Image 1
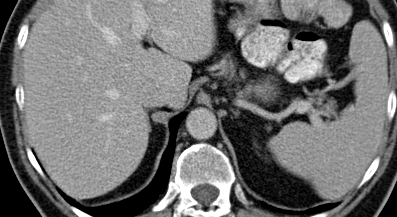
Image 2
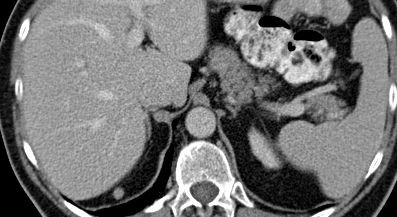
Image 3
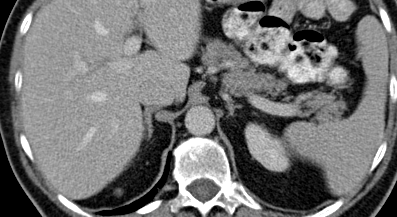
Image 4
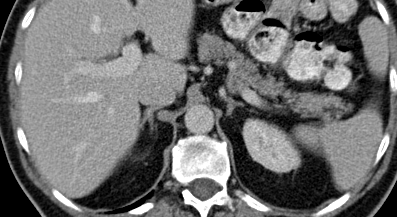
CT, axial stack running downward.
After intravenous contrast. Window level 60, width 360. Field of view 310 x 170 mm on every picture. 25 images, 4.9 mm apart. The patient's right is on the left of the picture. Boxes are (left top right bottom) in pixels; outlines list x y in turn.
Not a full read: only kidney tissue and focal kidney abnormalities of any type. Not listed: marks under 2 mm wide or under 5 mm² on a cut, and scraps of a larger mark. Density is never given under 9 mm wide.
The left kidney comes into view on image 2. On image 2, left kidney (248 129 282 170). No lesion is marked on images 1 to 4.
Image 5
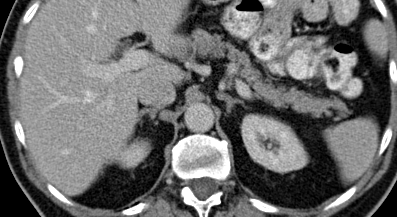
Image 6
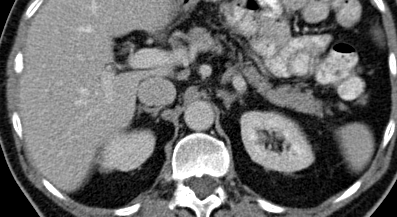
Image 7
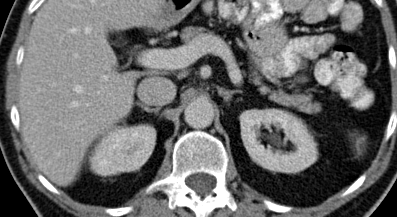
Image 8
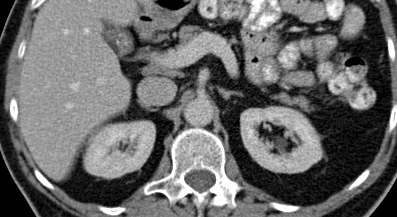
The right kidney comes into view on image 5. On image 5, right kidney (112 138 152 169) and left kidney (240 113 309 175). Images 5 to 8: no lesion recorded.
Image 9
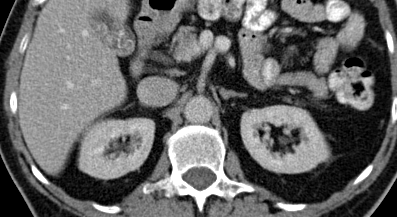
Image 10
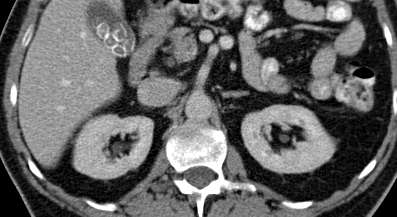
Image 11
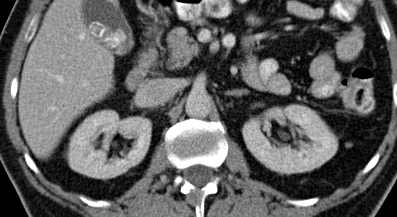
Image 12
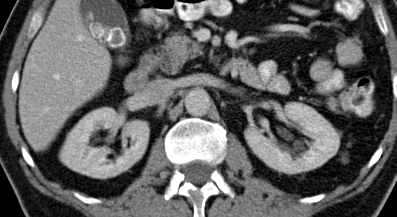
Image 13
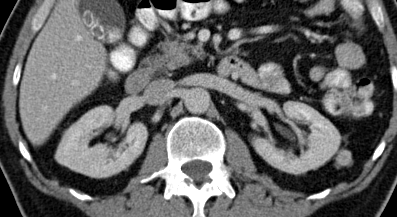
On image 9, right kidney (77 117 157 182) and left kidney (239 103 329 175). A lesion on the left continues beyond image 13.
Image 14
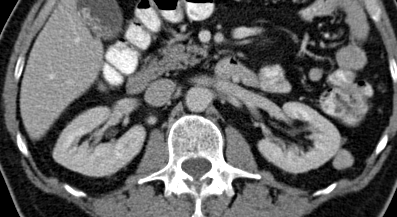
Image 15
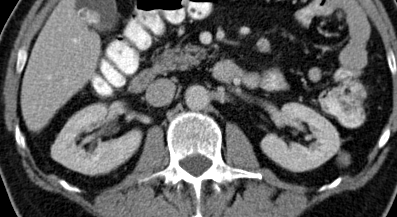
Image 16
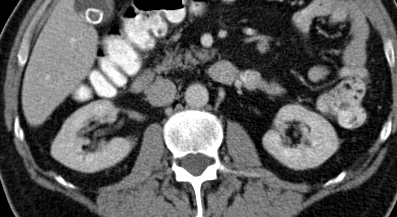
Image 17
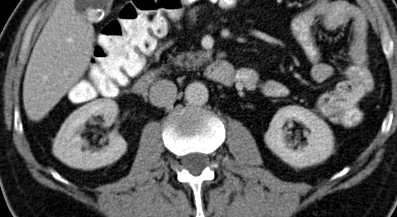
On image 14, right kidney (51 104 147 177) and left kidney outline (289 102 298 102 314 109 321 116 328 119 334 125 340 136 341 146 337 154 329 162 316 170 310 170 308 172 302 173 291 173 283 171 275 164 269 162 259 150 259 141 264 139 268 139 274 142 275 144 285 146 288 149 299 149 301 153 302 151 305 152 314 143 313 134 310 131 309 125 299 119 293 119 287 116 284 109 285 105). The left kidney has a lesion of 16 x 14 mm, lateral lower pole, on images 12 to 15, widest on image 14 at (334 149 354 170); average density 90 HU, hypodense to the adjacent parenchyma (115 HU).
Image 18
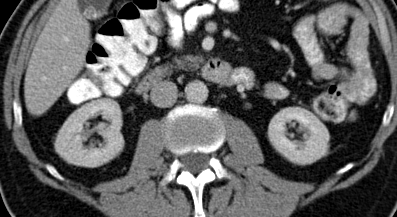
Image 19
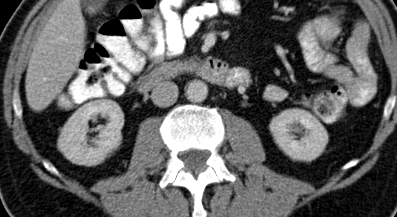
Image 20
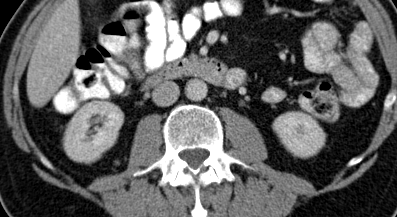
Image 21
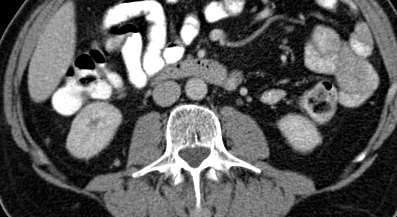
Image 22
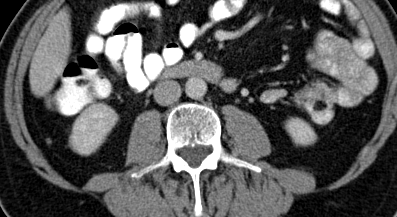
On image 19, right kidney (57 97 126 167) and left kidney (268 107 330 163). Images 18 to 22: no lesion recorded.
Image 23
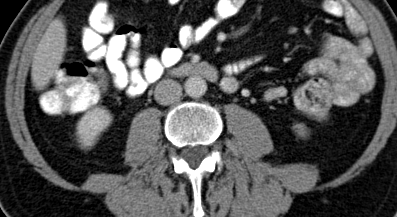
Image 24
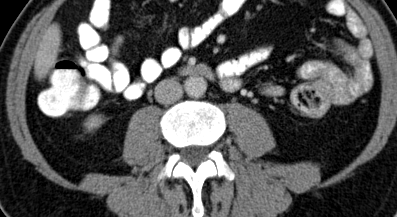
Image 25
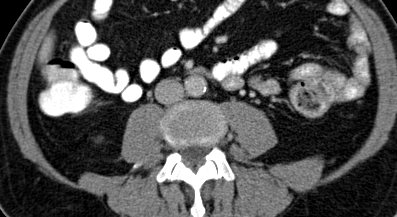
On image 24, right kidney (83 112 106 133). No lesion is marked on images 23 to 25. The left kidney ends on image 23. The right kidney ends on image 24.
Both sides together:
Right kidney: about 11 cm long, about 150 mL of kidney tissue, no marked lesions.
The left kidney measures about 11.5 cm from pole to pole (tissue volume about 150 mL), with one marked lesion.